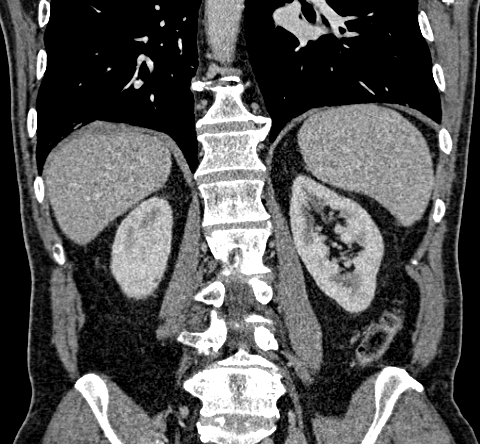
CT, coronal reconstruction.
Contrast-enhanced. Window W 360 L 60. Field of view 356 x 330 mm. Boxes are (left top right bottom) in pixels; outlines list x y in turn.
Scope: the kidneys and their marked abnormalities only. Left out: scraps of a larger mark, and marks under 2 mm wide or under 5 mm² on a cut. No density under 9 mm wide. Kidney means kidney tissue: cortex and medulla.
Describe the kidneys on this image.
Right kidney tissue: outline (151 197 164 198 170 203 170 209 173 215 173 221 171 229 171 245 169 259 167 262 166 270 162 278 156 284 156 286 144 298 133 298 131 295 122 289 114 278 111 277 111 255 114 247 114 240 117 230 124 218 133 208). Left kidney tissue: outline (299 174 305 174 316 182 357 202 369 214 381 234 382 239 384 241 385 254 377 273 374 297 369 306 363 311 350 312 344 309 334 299 322 290 306 268 304 262 297 251 294 243 290 220 290 200 294 180).
The left kidney shows no marked focal lesion here.